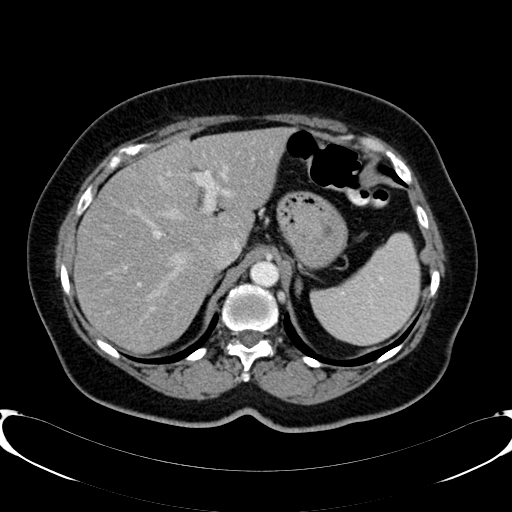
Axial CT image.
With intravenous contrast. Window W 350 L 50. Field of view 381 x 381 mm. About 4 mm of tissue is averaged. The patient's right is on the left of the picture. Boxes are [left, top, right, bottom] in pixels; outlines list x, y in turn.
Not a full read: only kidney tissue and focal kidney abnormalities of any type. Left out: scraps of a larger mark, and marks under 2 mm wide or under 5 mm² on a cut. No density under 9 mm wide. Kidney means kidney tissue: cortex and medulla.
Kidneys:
No kidney is on this slice, which lies less than 3 cm above the level of the kidneys.